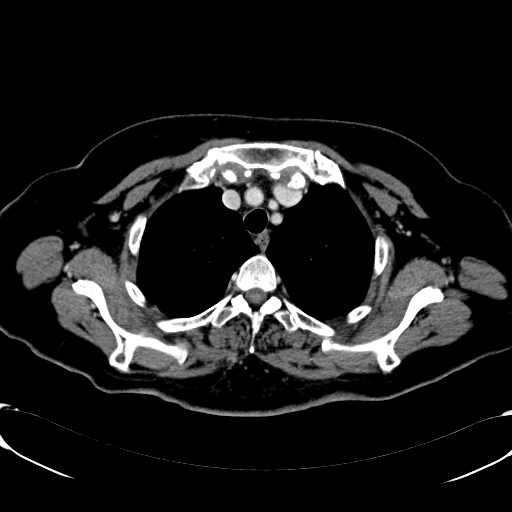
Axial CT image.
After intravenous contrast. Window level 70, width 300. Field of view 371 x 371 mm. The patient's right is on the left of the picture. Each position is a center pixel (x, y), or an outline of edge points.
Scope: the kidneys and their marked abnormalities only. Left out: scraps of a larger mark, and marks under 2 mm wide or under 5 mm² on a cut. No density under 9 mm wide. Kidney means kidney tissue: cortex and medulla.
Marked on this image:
No kidney is on this slice, which lies about 20 cm above the level of the kidneys.